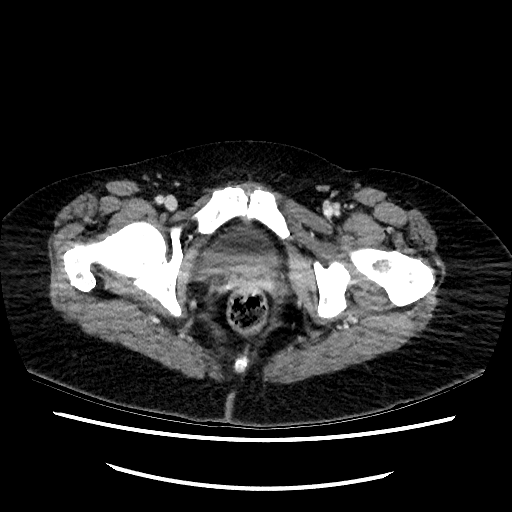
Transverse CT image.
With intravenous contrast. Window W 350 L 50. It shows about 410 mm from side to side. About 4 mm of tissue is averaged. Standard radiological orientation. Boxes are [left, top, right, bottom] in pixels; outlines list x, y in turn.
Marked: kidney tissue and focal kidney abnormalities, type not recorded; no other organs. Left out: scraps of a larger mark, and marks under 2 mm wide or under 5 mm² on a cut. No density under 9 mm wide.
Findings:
No kidney is on this slice, which lies about 15 cm below the level of the kidneys.